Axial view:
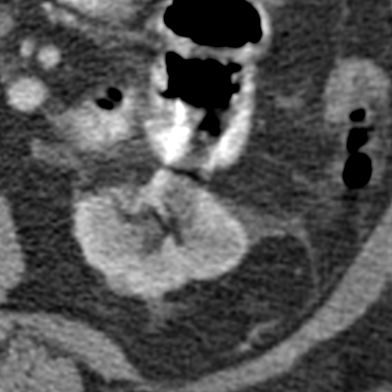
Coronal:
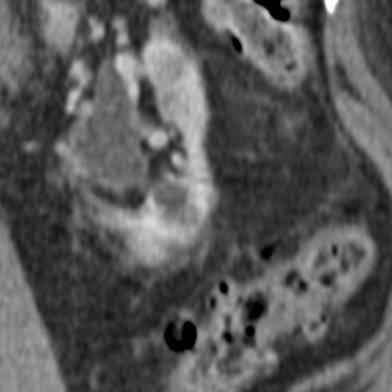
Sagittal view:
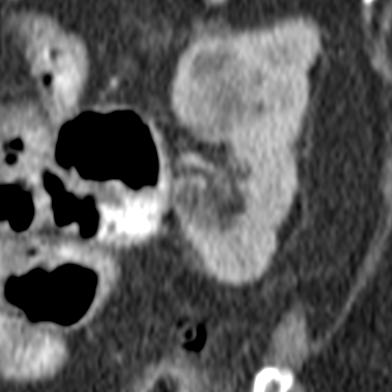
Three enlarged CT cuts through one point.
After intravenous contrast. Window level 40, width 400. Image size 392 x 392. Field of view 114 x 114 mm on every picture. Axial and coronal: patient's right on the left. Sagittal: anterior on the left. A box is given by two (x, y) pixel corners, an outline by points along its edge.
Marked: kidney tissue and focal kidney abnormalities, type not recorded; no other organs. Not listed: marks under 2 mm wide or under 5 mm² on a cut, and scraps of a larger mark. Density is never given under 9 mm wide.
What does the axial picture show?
Left kidney tissue: in two parts, outline (202, 189) (208, 192) (213, 200) (219, 201) (225, 207) (225, 212) (233, 215) (239, 221) (239, 226) (247, 234) (249, 242) (247, 255) (239, 260) (233, 272) (228, 272) (218, 278) (192, 278) (189, 281) (185, 281) (180, 289) (172, 289) (166, 292) (160, 300) (143, 300) (141, 295) (113, 289) (109, 285) (109, 280) (82, 255) (81, 246) (76, 236) (76, 210) (79, 204) (88, 200) (91, 195) (102, 192) (114, 206) (119, 206) (121, 211) (136, 223) (137, 232) (142, 237) (145, 246) (149, 250) (157, 250) (159, 245) (165, 242) (168, 237) (177, 236) (180, 233) (181, 222) (176, 214) (182, 211) (197, 196) (198, 190) and (130, 169)-(178, 213); the slice crosses its lower third.
11 x 10 mm abnormality of the left kidney, anterior part, at (162, 174)-(199, 216); average density 30 HU, lower than the kidney tissue beside it (about 90 HU).
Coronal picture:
Left kidney tissue: in two parts, outline (43, 0) (68, 0) (71, 3) (78, 5) (78, 27) (75, 38) (70, 43) (54, 44) (43, 32) (43, 27) (40, 21) (40, 6) and outline (154, 34) (166, 35) (183, 46) (194, 57) (201, 71) (208, 103) (206, 156) (212, 185) (216, 191) (208, 217) (198, 232) (197, 238) (188, 248) (179, 250) (163, 265) (158, 266) (151, 266) (139, 260) (128, 247) (121, 234) (117, 230) (111, 229) (99, 218) (99, 213) (108, 216) (129, 216) (136, 210) (143, 208) (148, 199) (153, 198) (162, 207) (164, 211) (162, 216) (168, 223) (181, 227) (198, 223) (195, 217) (196, 211) (187, 202) (188, 197) (184, 187) (179, 183) (161, 183) (160, 180) (167, 170) (180, 168) (184, 165) (184, 153) (178, 135) (163, 125) (161, 104) (155, 99) (151, 89) (142, 78) (140, 69) (141, 51).
- Abnormality of the left kidney, at (77, 189)-(97, 201); only its edge is cut here.
- Abnormality of the left kidney, 6 x 4 mm, at (149, 19)-(173, 36).
- The left kidney has an abnormality of 15 x 11 mm, lower third, at (152, 180)-(199, 229).
- Left renal abnormality, at (166, 57)-(186, 76); seen only at its margin on this cut.
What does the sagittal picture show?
Left kidney tissue: outline (289, 19) (306, 19) (314, 23) (319, 30) (320, 37) (317, 60) (310, 73) (310, 102) (303, 134) (296, 151) (299, 187) (287, 218) (275, 228) (277, 230) (276, 249) (268, 269) (257, 281) (252, 281) (242, 286) (228, 286) (207, 276) (201, 263) (196, 258) (182, 226) (194, 225) (202, 228) (211, 222) (211, 216) (214, 212) (224, 219) (229, 219) (233, 216) (242, 205) (236, 172) (231, 162) (230, 151) (224, 142) (220, 139) (193, 133) (181, 126) (173, 105) (174, 79) (181, 56) (187, 52) (200, 35) (220, 30) (237, 33) (246, 29) (259, 29).
- 15 x 11 mm abnormality of the left kidney, anterior lower third, at (171, 178)-(216, 230).
- The left kidney has an abnormality of 13 x 9 mm, anterior part, at (190, 39)-(234, 78).
- Left renal abnormality, at (194, 22)-(211, 36); under 5 mm on this cut.
- Left renal abnormality, at (251, 99)-(267, 113); under 5 mm on this cut.
- Left renal abnormality, at (252, 69)-(266, 85); smaller than 5 mm in this plane.
The abnormality at (162, 174)-(199, 216) (axial), (152, 180)-(199, 229) (coronal) and (171, 178)-(216, 230) (sagittal) is one and the same: left kidney, anterior lower third, 13 x 12 x 14 mm (transverse x AP x craniocaudal).